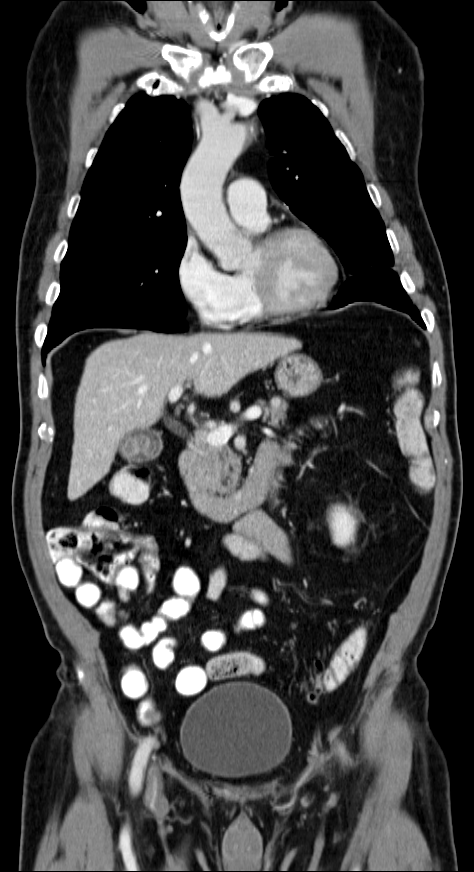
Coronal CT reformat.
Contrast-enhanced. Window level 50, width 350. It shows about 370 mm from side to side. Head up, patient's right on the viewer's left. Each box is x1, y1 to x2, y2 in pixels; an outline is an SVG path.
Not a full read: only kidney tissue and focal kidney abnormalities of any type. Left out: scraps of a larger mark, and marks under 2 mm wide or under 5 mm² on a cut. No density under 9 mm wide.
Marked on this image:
The right kidney is not seen on this cut. Left kidney x1=326 y1=505 x2=359 y2=549.
No focal abnormality is marked in the left kidney on this image.